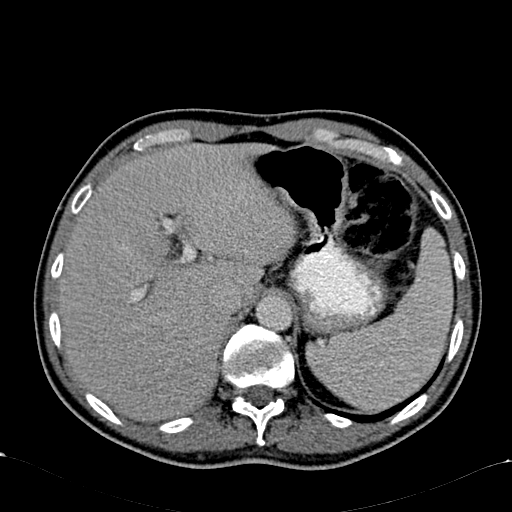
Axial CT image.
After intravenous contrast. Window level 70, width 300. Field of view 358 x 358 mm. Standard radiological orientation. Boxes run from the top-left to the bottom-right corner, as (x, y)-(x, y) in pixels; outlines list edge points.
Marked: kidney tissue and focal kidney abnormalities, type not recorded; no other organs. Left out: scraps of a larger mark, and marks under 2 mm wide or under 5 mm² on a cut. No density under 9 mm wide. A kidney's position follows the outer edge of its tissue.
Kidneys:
The slice lies above the level of the kidney, by less than 3 cm; no kidney tissue is cut.